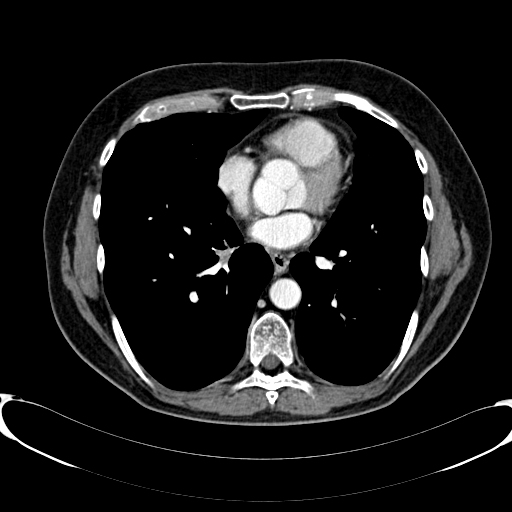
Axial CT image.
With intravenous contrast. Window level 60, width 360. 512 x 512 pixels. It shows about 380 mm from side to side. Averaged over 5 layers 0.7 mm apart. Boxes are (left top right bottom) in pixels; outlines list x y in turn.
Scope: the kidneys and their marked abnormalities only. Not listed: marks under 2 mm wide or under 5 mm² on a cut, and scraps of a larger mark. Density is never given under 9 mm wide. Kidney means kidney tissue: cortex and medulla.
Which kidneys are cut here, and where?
This slice is roughly 13 cm above the level of the kidneys and shows no kidney.
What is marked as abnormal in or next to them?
None.